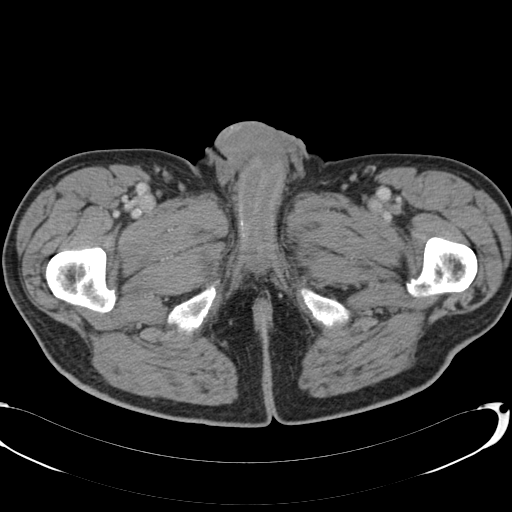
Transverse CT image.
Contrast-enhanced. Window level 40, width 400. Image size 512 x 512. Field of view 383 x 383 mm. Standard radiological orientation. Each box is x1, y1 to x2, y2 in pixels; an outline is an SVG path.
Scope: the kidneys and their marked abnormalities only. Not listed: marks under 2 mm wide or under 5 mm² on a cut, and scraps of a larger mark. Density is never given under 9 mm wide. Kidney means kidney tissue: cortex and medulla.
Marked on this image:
The slice lies below the level of the kidneys, by roughly 17 cm; no kidney tissue is cut.